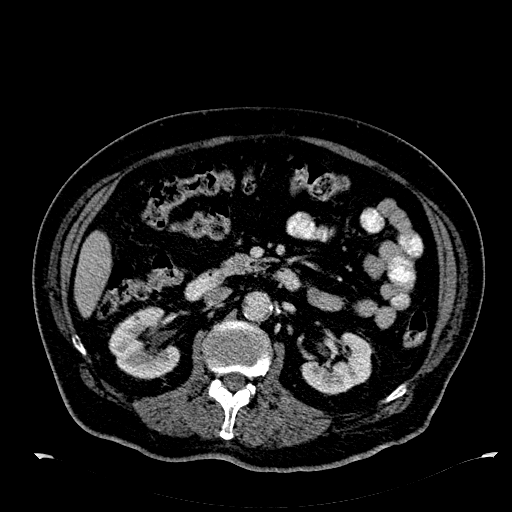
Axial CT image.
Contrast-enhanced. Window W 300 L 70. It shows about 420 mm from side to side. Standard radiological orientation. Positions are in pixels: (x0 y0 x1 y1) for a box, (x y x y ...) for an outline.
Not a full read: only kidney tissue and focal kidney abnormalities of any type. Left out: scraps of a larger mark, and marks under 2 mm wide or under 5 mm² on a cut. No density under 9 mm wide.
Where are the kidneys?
Right kidney tissue: outline (150 306 161 308 163 311 163 316 154 327 147 328 143 331 143 333 139 336 139 342 143 344 144 349 150 352 151 354 156 354 157 352 165 350 169 346 177 347 179 351 179 360 176 367 174 367 172 371 162 375 161 377 152 379 141 379 138 377 133 377 131 374 124 372 118 366 117 358 112 354 110 349 110 340 112 334 115 332 119 324 125 321 130 316 132 316 134 313), at the level of its middle third. Left kidney tissue: outline (344 333 352 333 360 336 362 339 366 340 371 346 371 374 369 375 366 382 356 385 354 388 346 391 345 393 322 393 321 391 313 388 306 382 304 376 302 375 302 364 306 362 317 362 320 366 328 369 329 371 331 371 336 363 348 362 351 355 351 352 349 348 345 346 341 341 341 335), at the level of its middle third.
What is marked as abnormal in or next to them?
Focal abnormality of the right kidney, at (133 314 141 321); smaller than 5 mm in this plane.
No focal abnormality is marked in the left kidney on this image.